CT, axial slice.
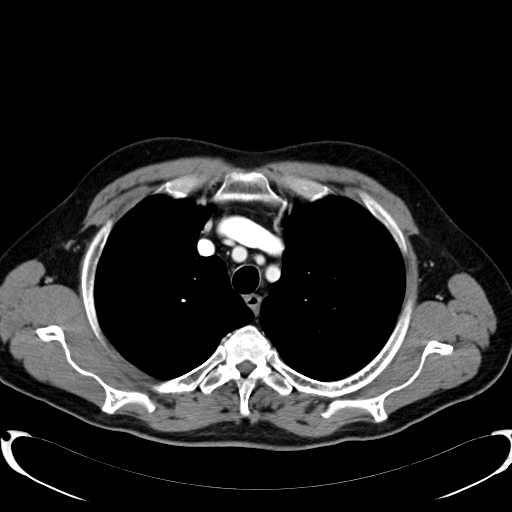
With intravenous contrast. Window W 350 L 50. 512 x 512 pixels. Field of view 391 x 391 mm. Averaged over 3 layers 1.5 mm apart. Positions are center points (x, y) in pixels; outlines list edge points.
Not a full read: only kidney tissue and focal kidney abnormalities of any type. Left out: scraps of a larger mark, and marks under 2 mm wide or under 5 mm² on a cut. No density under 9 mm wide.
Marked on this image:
No kidney is on this slice, which lies roughly 26 cm above the level of the kidney.